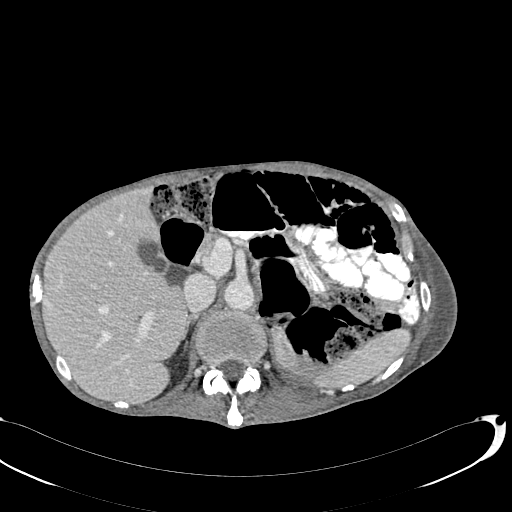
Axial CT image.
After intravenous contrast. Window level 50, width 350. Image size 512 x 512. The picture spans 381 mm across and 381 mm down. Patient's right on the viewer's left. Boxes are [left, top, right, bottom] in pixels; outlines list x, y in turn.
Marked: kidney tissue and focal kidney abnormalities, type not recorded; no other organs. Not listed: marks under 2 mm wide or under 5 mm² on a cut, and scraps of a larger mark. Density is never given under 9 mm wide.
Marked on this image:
The slice lies above the level of the kidney, by less than 3 cm; no kidney tissue is cut.